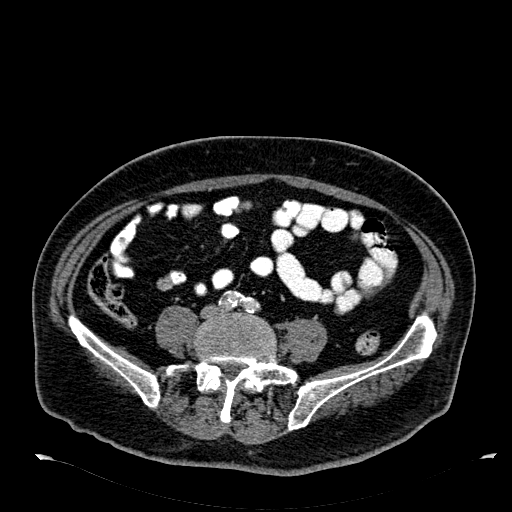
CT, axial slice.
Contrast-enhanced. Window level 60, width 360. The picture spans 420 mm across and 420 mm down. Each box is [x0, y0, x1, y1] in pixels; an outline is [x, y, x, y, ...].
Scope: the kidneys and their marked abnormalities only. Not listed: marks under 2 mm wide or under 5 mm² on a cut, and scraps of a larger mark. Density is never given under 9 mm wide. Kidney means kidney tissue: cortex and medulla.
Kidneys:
No kidney is on this slice, which lies roughly 6 cm below the level of the kidneys.